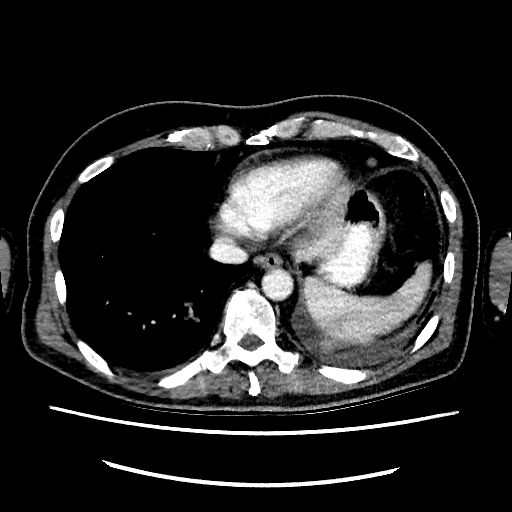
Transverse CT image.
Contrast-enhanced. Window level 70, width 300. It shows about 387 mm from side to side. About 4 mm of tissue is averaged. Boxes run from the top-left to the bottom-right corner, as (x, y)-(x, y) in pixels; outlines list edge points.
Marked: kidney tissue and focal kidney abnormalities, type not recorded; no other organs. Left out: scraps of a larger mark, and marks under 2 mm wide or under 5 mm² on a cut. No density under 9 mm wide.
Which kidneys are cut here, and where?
The slice lies above the level of the kidney, by roughly 6 cm; no kidney tissue is cut.
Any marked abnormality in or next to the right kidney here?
No.
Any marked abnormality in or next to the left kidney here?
No.